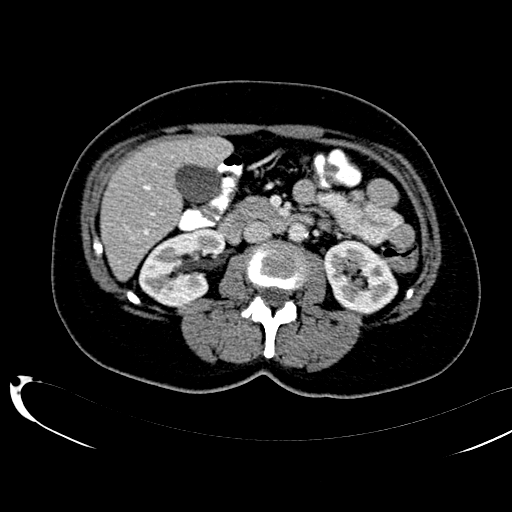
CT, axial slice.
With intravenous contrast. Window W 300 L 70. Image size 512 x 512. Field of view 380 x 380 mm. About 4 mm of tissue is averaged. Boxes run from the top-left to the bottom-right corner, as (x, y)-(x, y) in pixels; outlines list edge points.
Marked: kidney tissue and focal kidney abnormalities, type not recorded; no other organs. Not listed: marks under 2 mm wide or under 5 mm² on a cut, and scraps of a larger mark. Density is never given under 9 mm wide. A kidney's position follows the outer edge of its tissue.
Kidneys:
Right kidney (138, 228)-(226, 308), cut through its mid portion. Left kidney tissue: (322, 240)-(399, 315).
No focal lesion is recorded in either kidney on this cut.